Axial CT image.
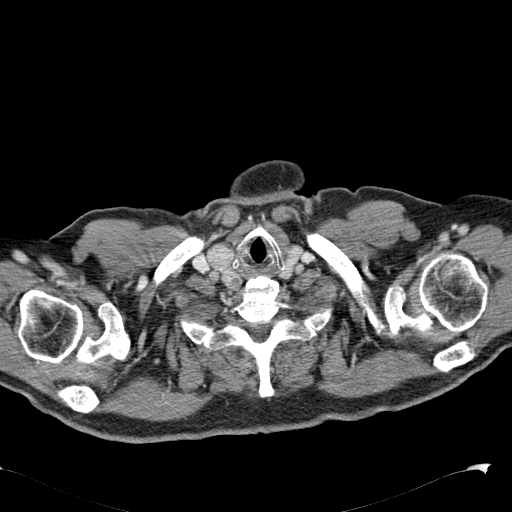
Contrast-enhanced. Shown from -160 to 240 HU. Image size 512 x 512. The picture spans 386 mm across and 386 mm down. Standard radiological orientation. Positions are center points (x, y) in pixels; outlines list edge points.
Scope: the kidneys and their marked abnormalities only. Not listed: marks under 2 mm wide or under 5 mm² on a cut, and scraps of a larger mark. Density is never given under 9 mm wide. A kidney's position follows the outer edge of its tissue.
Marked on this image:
No kidney is on this slice, which lies about 32 cm above the level of the kidney.